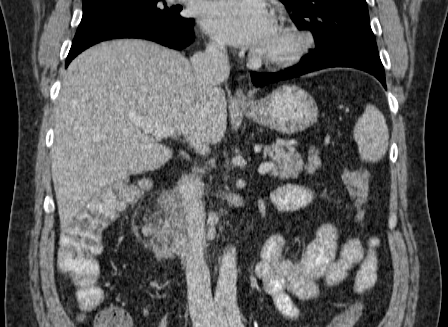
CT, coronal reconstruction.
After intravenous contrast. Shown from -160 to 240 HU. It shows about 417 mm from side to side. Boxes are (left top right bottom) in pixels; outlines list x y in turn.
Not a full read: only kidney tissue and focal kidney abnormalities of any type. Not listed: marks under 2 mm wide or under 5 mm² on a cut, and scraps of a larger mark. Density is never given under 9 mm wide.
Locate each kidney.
Right kidney tissue: in two parts, outline (147 221 164 222 167 227 168 233 162 232 163 230 159 229 155 230 152 232 151 233 152 235 144 235 143 228) and (158 193 179 206). The left kidney is not seen on this cut.
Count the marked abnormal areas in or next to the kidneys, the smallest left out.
Two.
- The right kidney has a focal lesion of 15 by 6 mm, at (149 228 167 236).
- Focal lesion of the right kidney, at (155 199 174 207); seen only at its margin on this cut.